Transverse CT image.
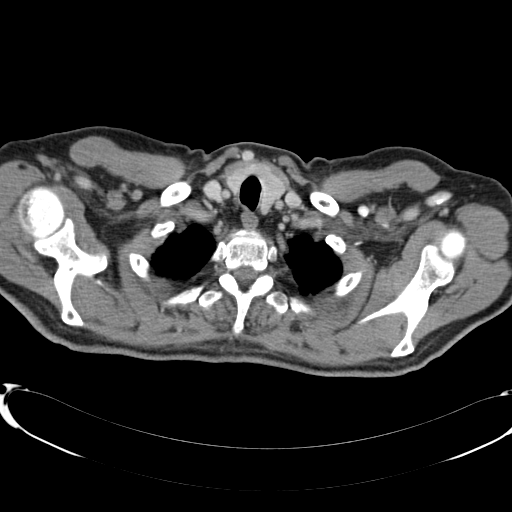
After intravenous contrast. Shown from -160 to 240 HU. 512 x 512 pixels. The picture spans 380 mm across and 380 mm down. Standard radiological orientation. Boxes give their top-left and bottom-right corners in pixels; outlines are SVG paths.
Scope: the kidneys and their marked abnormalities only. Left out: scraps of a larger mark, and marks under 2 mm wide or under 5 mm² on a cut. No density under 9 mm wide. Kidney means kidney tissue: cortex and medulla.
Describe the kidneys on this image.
No kidney is on this slice, which lies about 30 cm above the level of the kidney.